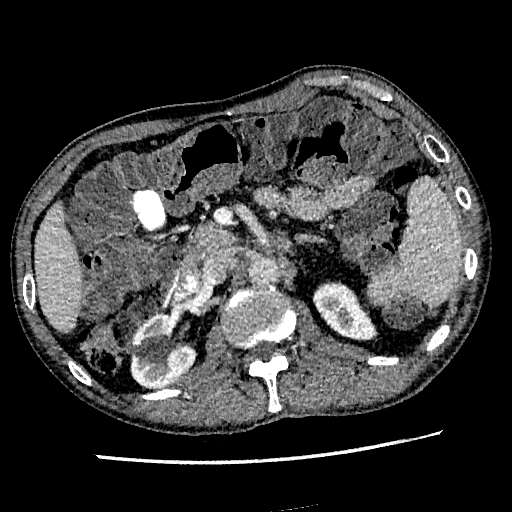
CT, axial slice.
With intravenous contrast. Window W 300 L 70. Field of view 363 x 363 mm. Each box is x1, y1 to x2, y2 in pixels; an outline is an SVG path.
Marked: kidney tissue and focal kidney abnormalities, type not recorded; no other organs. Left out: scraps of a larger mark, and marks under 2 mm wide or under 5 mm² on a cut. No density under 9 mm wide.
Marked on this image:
Right kidney tissue: outline M157 314H169L166 315L169 316L174 322V328L172 332L167 335L157 334L147 337L141 342L140 345L136 347L135 355L139 359V364L142 367L147 364H154L155 366L151 369L152 372L157 375L160 370L165 371L168 368L169 355L173 351H176L180 345L193 348L196 352V356L191 367L181 378H179L168 387L154 389L142 386L132 375L131 366L132 345L138 331L148 320L157 316Z. Left kidney tissue: outline M326 284L344 285L354 293L355 297L357 298L358 304L364 310L365 314L368 316L372 325L374 326L375 334L371 339L363 340L353 339L352 337L341 336L320 315L315 303V293L320 286Z; the slice crosses its upper pole.
The right kidney has a focal abnormality of 32 mm, outline M171 333L172 335L170 339L172 341L176 338L175 343H178V350L174 351L169 356L168 369L166 371L161 370L159 374L155 375L152 373L151 368L155 365L154 364H148L141 367L138 363L139 360L135 356L136 346L139 345L141 341L146 337L156 334L168 335Z; mean about 25 HU, lower than the kidney tissue beside it (about 160 HU).
No focal abnormality is recorded in the left kidney on this cut.